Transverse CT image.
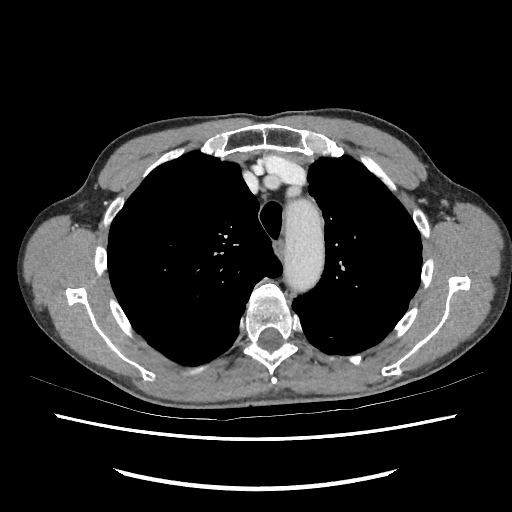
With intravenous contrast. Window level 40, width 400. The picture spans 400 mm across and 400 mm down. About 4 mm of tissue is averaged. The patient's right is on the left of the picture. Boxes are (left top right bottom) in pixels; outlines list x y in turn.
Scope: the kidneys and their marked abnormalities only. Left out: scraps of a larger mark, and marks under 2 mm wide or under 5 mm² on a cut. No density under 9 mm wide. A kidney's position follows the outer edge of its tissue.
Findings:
No kidney is on this slice, which lies roughly 20 cm above the level of the kidneys.